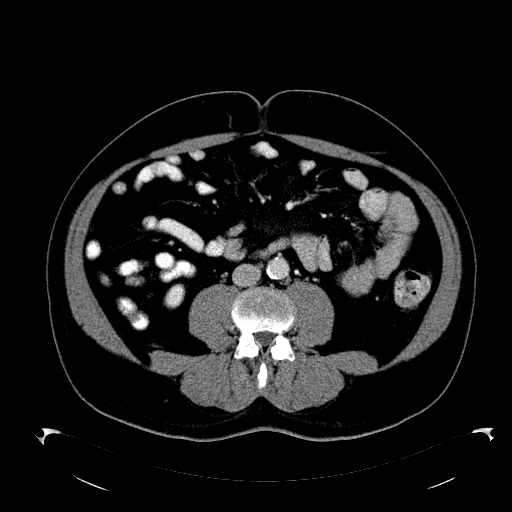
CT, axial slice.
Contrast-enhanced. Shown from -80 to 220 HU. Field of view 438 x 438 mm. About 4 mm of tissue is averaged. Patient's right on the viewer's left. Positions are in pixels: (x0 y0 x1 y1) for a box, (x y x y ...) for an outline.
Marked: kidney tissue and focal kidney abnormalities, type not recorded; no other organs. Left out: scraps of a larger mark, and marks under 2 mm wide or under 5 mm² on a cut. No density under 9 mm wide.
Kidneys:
Right kidney tissue: (164 284 186 309); the slice crosses its lower third. No left kidney on this image.
The right kidney shows no marked lesion here.